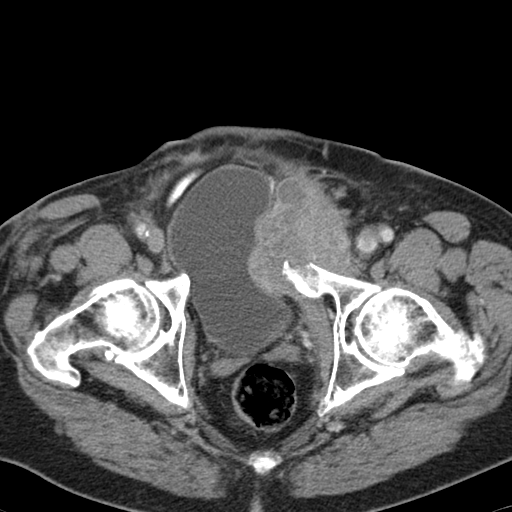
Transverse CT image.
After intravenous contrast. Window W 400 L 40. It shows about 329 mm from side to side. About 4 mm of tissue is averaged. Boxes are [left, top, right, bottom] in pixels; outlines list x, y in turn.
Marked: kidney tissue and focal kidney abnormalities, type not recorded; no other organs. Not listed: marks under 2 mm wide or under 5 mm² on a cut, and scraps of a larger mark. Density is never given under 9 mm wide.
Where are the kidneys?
No kidney is on this slice, which lies roughly 16 cm below the level of the kidneys.
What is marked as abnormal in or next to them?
None.